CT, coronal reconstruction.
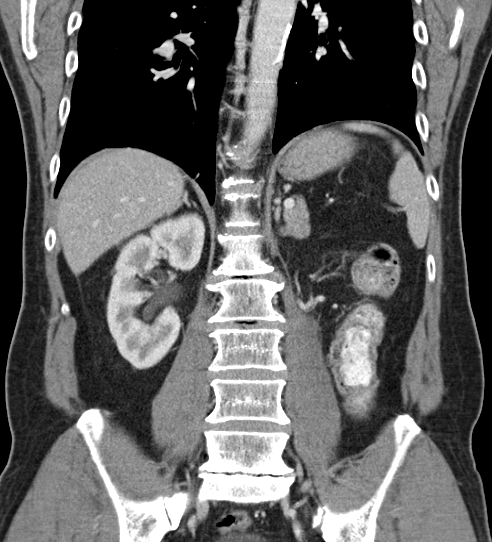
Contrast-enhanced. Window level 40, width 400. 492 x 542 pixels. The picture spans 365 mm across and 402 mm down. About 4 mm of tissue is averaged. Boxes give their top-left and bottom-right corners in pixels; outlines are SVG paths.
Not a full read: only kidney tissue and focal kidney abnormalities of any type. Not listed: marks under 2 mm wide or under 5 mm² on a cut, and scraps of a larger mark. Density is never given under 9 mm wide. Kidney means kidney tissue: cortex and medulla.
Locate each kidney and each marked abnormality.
Right kidney tissue: outline M187 216L198 217L203 224L205 231L201 254L194 267L189 270H179L173 267L168 259V251L164 247L161 246L158 250V254L156 257V264L151 271L145 273L137 280L139 289L148 294L134 309L135 316L141 322L150 326L153 325L167 308L172 309L180 318L181 321V327L178 336L168 352L154 365L148 368H137L123 356L118 349L116 339L112 335L108 323V305L110 295L109 292L113 285L115 274L117 272L116 267L120 255L132 239L138 235L150 236L152 234L153 228L165 222L174 221Z. The left kidney is absent.
The right kidney shows no marked lesion here.